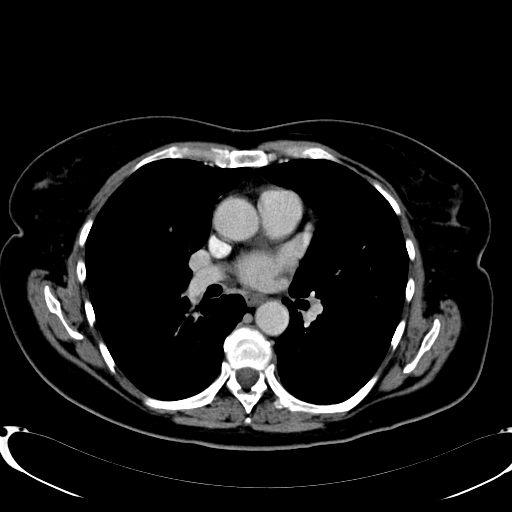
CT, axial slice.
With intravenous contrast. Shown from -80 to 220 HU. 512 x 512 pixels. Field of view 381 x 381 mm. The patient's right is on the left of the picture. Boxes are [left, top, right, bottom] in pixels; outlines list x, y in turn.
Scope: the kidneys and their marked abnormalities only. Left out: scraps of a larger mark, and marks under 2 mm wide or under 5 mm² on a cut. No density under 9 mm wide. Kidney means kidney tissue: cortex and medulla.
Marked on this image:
This slice is about 13 cm above the level of the kidneys and shows no kidney.